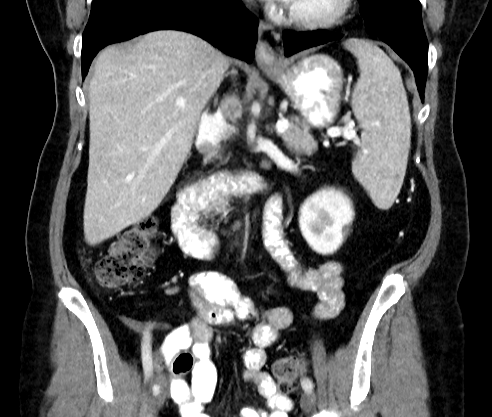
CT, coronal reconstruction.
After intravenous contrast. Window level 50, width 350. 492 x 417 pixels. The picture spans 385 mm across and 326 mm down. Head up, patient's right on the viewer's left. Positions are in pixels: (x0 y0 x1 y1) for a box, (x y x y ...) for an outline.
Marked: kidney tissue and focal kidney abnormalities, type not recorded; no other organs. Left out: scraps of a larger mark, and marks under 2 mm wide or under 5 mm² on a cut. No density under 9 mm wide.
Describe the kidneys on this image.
No right kidney on this image. Left kidney tissue: outline (327 188 335 188 341 194 346 196 349 199 352 207 352 219 350 226 344 233 339 247 331 255 318 253 307 242 301 232 299 223 299 214 301 207 311 197).
No focal abnormality is marked in the left kidney on this image.